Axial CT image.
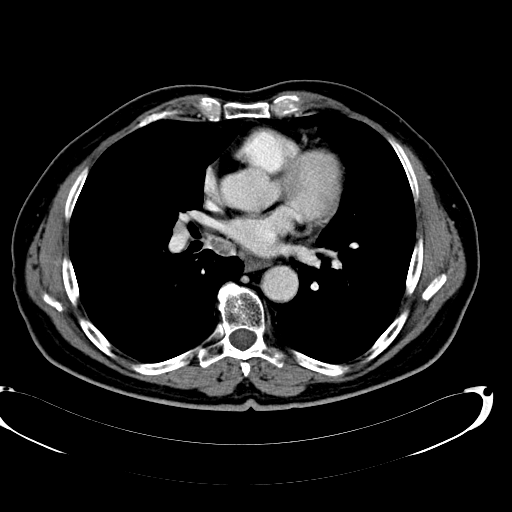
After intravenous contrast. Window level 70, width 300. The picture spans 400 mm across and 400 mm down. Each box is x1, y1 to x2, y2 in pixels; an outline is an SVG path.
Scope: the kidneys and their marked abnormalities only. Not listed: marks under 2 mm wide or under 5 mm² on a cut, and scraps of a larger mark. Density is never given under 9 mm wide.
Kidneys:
The slice lies above the level of the kidney, by roughly 14 cm; no kidney tissue is cut.